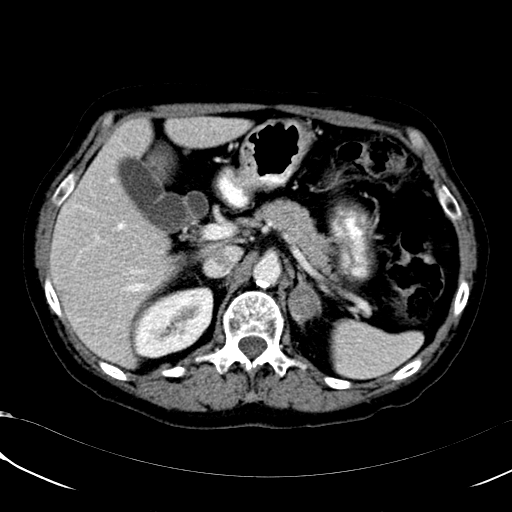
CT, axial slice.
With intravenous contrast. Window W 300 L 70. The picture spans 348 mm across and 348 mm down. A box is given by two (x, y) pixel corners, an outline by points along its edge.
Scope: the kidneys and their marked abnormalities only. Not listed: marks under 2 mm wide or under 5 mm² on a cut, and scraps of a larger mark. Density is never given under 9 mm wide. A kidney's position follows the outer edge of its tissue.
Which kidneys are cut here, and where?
The right renal parenchyma is at (133, 286)-(215, 360), cut through its upper third. The left kidney ends at about this level.
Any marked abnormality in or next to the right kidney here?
No. No focal lesion is recorded in the right kidney on this cut.
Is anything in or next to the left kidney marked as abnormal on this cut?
No.